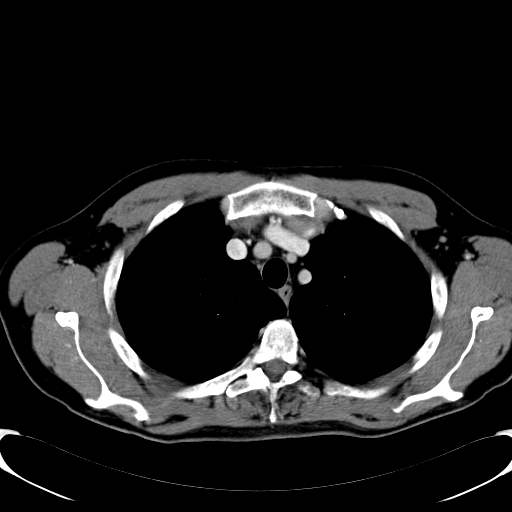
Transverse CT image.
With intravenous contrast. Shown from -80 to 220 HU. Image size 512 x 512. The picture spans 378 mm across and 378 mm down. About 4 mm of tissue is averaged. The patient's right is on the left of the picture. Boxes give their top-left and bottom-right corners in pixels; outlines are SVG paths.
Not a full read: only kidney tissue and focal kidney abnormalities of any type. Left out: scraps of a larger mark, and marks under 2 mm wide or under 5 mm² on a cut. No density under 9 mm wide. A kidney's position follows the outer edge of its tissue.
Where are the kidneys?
No kidney is on this slice, which lies about 24 cm above the level of the kidney.
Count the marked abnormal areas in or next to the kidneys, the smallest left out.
None.